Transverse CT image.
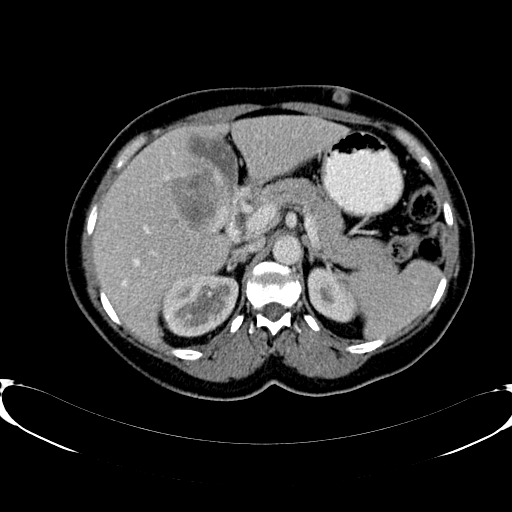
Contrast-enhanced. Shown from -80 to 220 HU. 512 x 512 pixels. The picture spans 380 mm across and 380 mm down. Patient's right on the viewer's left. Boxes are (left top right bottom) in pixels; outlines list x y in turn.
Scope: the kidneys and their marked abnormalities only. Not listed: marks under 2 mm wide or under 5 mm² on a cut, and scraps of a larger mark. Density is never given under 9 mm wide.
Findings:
The right renal parenchyma is at (161 272 241 339); the slice crosses its upper pole. Left kidney (305 266 356 324), cut through its upper pole.
Abnormality of the right kidney, at (162 318 167 327); seen only at its margin on this cut. Abnormality of the right kidney, at (185 286 192 292); only its edge is cut here.
No focal abnormality is marked in the left kidney on this image.
Impression: two marked abnormalities on this image.